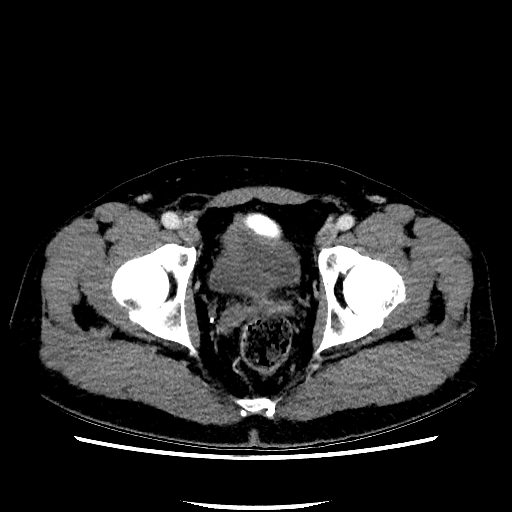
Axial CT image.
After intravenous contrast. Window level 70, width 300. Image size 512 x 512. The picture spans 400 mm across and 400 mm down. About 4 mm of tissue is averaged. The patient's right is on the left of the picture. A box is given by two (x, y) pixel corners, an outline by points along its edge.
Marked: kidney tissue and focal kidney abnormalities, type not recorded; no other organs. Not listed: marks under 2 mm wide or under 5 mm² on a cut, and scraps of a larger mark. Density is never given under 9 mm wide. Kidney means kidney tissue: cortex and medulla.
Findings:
This slice is roughly 18 cm below the level of the kidneys and shows no kidney.